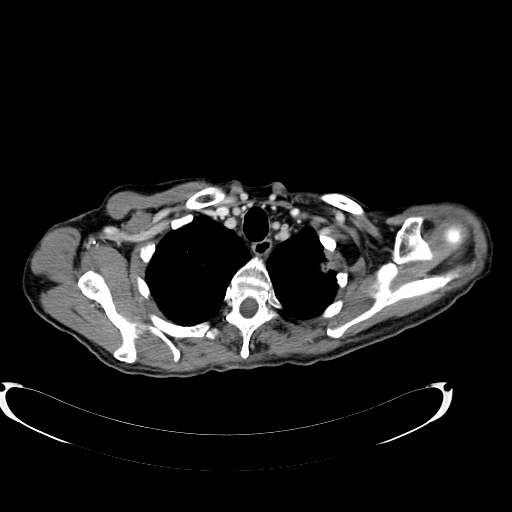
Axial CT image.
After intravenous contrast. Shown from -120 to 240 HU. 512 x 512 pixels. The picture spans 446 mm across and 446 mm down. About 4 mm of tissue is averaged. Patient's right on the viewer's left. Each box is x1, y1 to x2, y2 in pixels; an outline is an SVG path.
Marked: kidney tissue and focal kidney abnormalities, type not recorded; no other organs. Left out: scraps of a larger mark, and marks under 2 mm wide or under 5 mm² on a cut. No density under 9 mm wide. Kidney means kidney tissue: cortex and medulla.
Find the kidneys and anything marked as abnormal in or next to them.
No kidney is on this slice, which lies about 27 cm above the level of the kidneys.